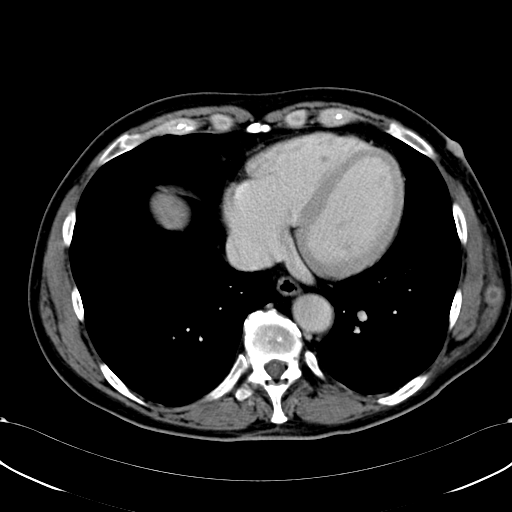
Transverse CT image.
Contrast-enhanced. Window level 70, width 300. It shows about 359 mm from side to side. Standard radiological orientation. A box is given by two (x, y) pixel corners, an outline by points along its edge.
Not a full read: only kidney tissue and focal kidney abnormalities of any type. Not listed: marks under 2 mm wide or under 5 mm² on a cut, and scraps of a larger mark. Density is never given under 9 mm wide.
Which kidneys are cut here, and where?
No kidney is on this slice, which lies roughly 9 cm above the level of the kidneys.
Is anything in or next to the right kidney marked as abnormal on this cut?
No.
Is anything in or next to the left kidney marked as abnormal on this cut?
No.